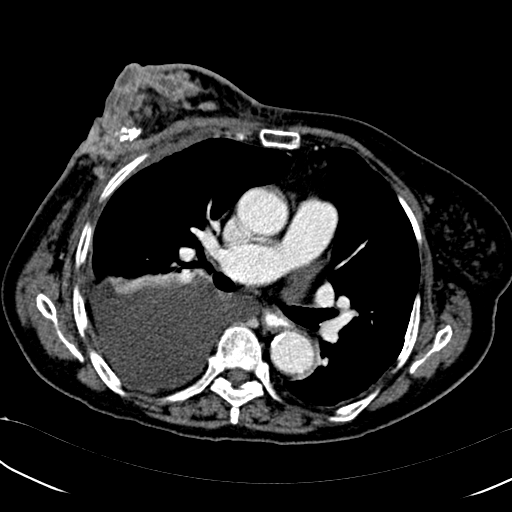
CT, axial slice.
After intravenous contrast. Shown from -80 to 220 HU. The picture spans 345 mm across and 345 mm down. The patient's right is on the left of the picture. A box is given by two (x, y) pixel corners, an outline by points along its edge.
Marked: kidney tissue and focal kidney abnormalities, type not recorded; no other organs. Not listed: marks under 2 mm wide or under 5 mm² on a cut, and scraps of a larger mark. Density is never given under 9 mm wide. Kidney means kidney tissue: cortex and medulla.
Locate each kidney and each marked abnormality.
This slice is about 13 cm above the level of the kidney and shows no kidney.